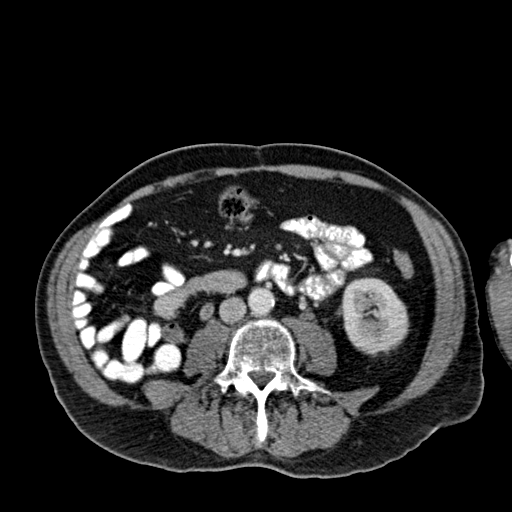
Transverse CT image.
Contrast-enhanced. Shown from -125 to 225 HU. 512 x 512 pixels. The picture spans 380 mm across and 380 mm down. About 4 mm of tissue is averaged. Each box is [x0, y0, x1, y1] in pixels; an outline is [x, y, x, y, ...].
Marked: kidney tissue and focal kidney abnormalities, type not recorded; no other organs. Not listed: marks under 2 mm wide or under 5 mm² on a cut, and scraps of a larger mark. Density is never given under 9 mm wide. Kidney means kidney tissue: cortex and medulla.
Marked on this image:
The right kidney is not seen on this cut. The left renal parenchyma is at [340, 276, 412, 358], at the level of its lower third.
The left kidney shows no marked abnormality here.